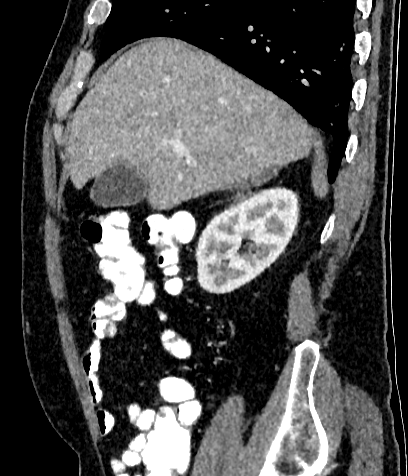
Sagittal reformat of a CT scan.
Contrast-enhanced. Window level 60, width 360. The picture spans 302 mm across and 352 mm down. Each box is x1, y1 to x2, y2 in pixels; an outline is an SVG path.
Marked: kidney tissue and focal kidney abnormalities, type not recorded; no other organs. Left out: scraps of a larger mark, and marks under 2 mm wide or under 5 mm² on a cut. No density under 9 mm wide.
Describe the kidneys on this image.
Right kidney tissue: outline M274 188H283L292 191L297 197L299 204L295 225V232L285 248L284 252L264 272L237 290L226 294H212L207 292L199 283V277L197 275L196 257L197 246L199 244L198 242L203 234L204 229L212 219L221 212L227 210L230 206L245 201L263 190Z.
40 by 14 mm mass next to the right kidney, outline M254 172H276L277 175L268 179L259 187H255L250 190L249 191L250 195L247 198L243 201L237 202L233 205L242 192L240 190L233 188L232 185H235L236 182H239L248 174Z; probably adrenal; average density 40 HU, darker than the nearby kidney tissue (about 185 HU).